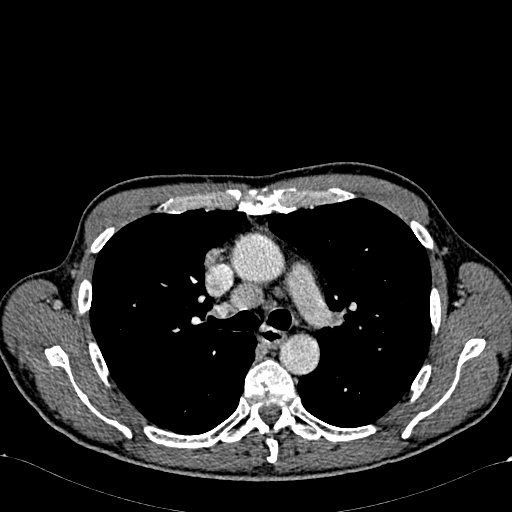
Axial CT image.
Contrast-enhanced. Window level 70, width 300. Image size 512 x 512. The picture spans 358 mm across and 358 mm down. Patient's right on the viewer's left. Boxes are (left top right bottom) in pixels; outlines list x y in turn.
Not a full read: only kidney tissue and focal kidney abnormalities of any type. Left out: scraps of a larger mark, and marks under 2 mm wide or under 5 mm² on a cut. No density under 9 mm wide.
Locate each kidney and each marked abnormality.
This slice is roughly 18 cm above the level of the kidney and shows no kidney.